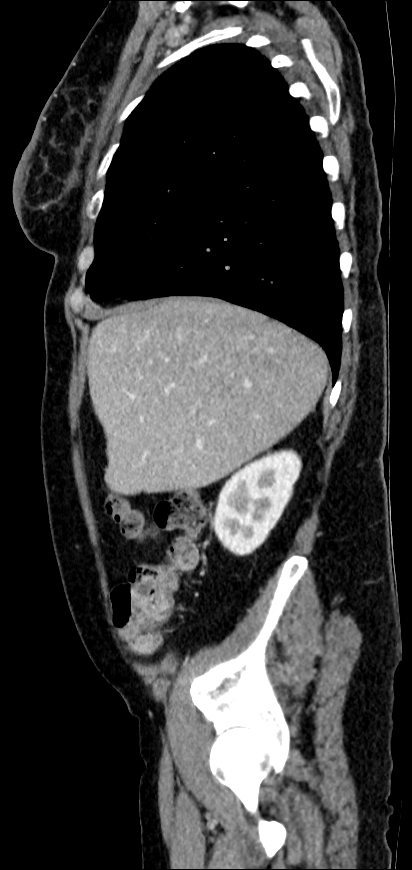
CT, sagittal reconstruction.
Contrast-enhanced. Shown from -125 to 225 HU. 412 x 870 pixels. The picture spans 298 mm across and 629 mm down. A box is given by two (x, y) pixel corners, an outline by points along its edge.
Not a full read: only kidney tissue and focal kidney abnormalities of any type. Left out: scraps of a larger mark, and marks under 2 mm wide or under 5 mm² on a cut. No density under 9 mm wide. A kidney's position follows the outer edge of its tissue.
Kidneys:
Right kidney tissue: outline (283, 451) (291, 451) (295, 453) (298, 458) (299, 473) (293, 485) (290, 498) (286, 502) (280, 516) (270, 528) (258, 547) (253, 552) (248, 554) (239, 554) (231, 551) (221, 542) (215, 529) (215, 515) (218, 508) (218, 502) (220, 499) (222, 489) (239, 471) (249, 466) (258, 459) (262, 457) (268, 457) (274, 453).
No focal abnormality is recorded in the right kidney on this cut.